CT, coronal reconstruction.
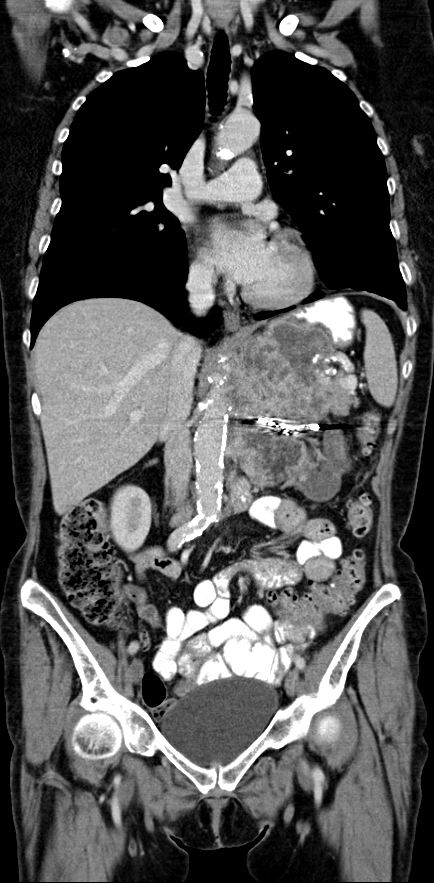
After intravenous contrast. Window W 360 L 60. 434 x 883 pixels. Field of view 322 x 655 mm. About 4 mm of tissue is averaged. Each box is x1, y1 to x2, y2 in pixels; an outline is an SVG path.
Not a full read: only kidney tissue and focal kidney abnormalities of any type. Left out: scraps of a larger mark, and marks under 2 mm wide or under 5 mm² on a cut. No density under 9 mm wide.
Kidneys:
Right kidney tissue: outline M128 486H137L147 493L152 506L151 527L149 529L148 535L144 543L135 550L123 549L117 543L112 530V505L114 497L119 490Z. No left kidney on this image.
No lesion is recorded in the right kidney on this cut.